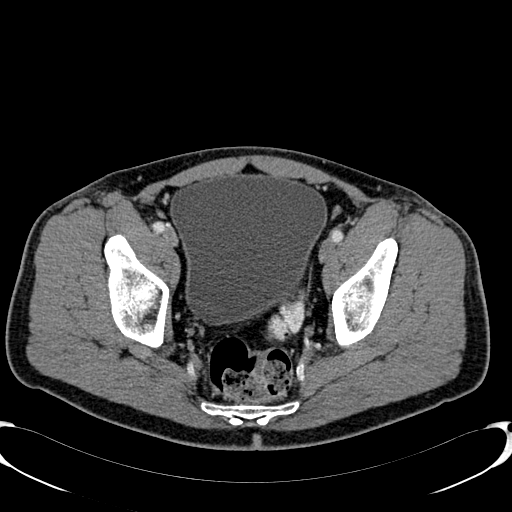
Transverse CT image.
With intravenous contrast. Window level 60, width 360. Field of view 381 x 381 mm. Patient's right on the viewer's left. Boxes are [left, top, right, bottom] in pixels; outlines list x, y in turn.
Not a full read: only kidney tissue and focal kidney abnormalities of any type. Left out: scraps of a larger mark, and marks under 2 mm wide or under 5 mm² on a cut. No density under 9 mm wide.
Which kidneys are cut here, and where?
No kidney is on this slice, which lies roughly 16 cm below the level of the kidneys.
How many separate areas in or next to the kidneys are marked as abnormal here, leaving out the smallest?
None.